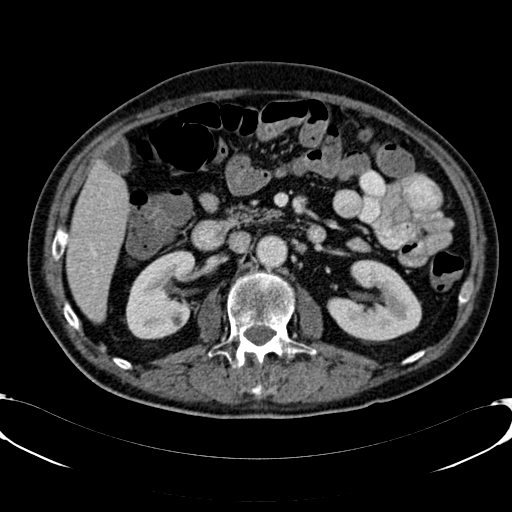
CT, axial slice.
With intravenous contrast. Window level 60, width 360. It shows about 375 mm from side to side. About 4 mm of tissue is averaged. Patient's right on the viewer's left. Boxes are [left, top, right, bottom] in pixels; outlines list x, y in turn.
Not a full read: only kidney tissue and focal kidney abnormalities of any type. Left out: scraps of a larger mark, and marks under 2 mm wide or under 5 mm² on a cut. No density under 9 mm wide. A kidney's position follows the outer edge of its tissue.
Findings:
Right kidney tissue: [124, 250, 197, 341], at the level of its mid portion. The left renal parenchyma is at [325, 258, 424, 342]; the slice crosses its mid portion.
| Finding | Site and notes | Size | Density | Location |
|---|---|---|---|---|
| focal abnormality, right kidney | only its edge is cut here | - | - | [169, 314, 184, 327] |
The left kidney shows no marked focal abnormality here.